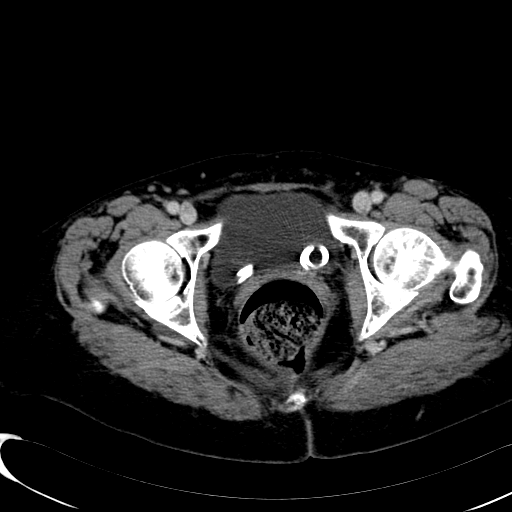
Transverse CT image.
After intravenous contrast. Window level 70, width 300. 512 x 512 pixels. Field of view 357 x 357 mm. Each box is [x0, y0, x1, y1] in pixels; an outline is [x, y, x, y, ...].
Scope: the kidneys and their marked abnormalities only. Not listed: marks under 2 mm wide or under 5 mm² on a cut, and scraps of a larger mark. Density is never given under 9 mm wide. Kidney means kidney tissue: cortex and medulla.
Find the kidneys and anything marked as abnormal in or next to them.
This slice is roughly 17 cm below the level of the kidneys and shows no kidney.